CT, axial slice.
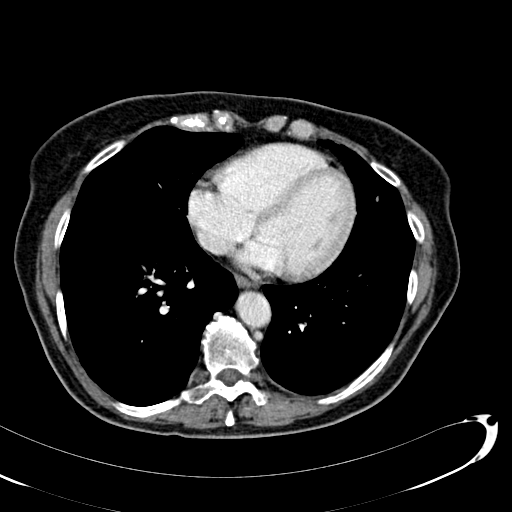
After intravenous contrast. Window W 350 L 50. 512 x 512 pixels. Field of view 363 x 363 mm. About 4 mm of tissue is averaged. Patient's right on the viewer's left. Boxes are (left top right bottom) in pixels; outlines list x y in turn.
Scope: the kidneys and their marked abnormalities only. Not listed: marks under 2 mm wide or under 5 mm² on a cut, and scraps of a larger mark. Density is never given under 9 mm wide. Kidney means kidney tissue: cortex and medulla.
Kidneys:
The slice lies above the level of the kidneys, by roughly 8 cm; no kidney tissue is cut.